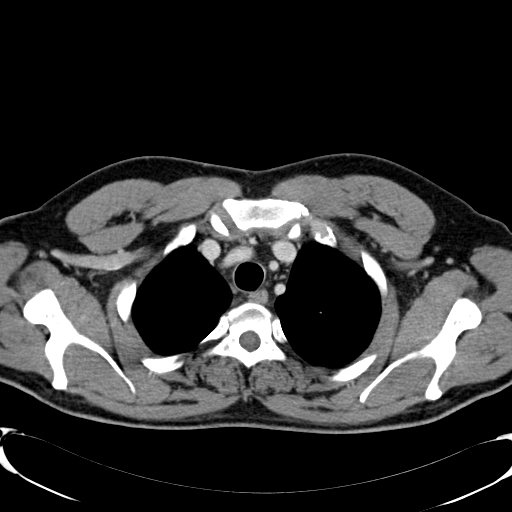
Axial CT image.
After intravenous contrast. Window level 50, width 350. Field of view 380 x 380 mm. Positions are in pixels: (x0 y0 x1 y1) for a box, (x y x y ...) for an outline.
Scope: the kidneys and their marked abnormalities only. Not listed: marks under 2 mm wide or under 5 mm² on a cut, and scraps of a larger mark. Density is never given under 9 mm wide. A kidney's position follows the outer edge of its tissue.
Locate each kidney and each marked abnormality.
No kidney is on this slice, which lies roughly 22 cm above the level of the kidneys.